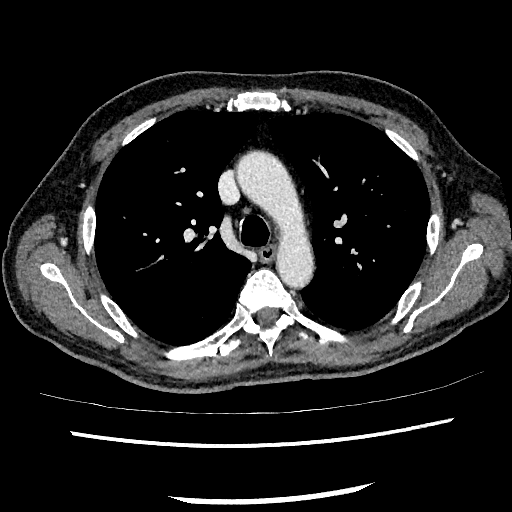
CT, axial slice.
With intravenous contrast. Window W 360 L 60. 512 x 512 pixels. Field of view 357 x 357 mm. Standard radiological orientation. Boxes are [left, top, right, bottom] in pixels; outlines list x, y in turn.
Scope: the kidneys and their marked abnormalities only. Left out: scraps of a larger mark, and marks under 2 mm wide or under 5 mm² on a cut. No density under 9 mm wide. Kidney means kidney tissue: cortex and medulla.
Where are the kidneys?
This slice is about 17 cm above the level of the kidneys and shows no kidney.
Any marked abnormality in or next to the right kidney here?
No.
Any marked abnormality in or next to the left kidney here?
No.